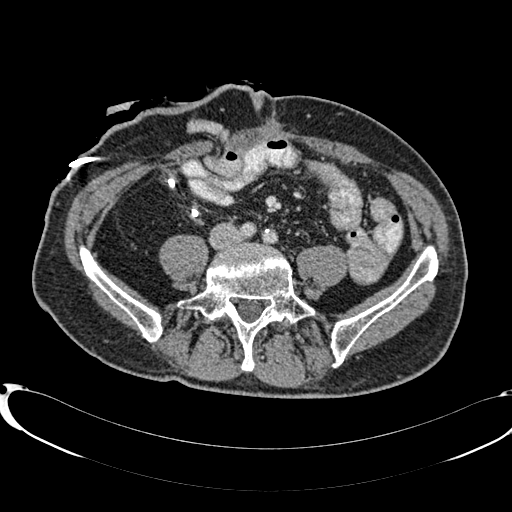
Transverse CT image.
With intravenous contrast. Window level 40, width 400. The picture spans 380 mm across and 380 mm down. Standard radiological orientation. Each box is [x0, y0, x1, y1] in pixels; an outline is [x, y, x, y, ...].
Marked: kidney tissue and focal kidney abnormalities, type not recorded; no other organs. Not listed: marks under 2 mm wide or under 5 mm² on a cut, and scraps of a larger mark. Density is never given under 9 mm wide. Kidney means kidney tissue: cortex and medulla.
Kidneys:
The slice lies below the level of the kidney, by less than 3 cm; no kidney tissue is cut.